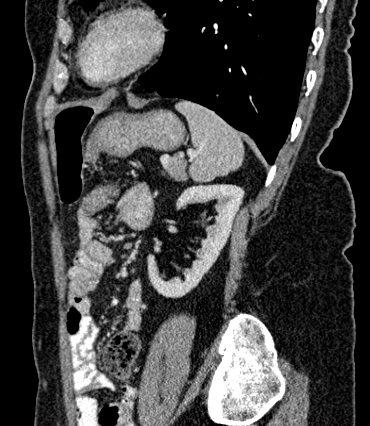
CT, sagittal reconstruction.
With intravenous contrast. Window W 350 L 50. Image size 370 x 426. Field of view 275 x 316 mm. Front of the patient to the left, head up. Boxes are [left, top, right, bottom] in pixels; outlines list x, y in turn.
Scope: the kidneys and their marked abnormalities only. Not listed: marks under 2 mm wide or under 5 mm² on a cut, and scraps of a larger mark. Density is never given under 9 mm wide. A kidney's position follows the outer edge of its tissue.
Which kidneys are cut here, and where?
The left renal parenchyma is at [146, 182, 245, 300].
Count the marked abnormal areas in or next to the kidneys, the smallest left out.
None.
No lesion is recorded in the left kidney on this cut.